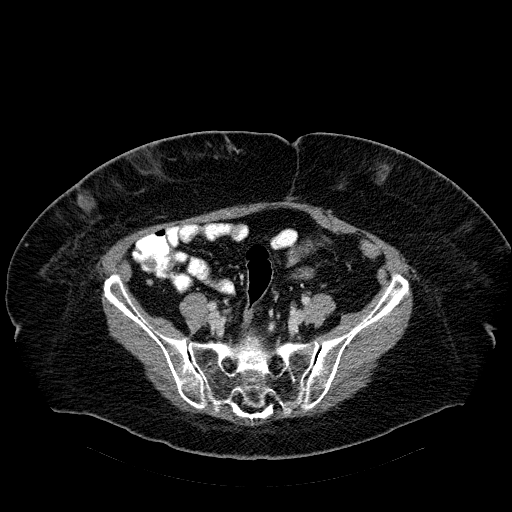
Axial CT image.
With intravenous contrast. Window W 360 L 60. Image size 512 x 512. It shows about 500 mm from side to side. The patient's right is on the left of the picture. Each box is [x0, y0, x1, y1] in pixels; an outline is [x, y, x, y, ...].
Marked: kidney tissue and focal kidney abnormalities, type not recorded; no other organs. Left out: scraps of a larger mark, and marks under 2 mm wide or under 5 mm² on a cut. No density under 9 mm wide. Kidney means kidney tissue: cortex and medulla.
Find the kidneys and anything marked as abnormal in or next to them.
The slice lies below the level of the kidneys, by roughly 10 cm; no kidney tissue is cut.